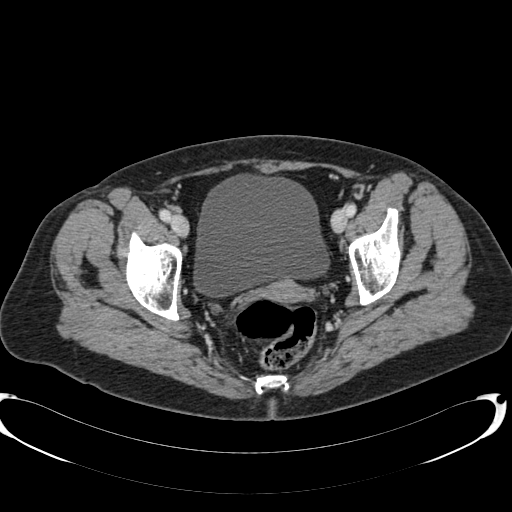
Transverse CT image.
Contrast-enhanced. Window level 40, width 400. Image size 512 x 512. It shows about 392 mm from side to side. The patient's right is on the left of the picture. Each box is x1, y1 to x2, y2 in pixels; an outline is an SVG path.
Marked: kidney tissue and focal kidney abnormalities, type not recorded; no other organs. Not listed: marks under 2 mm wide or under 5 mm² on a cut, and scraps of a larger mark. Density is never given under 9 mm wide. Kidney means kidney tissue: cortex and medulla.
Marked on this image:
No kidney is on this slice, which lies roughly 14 cm below the level of the kidneys.